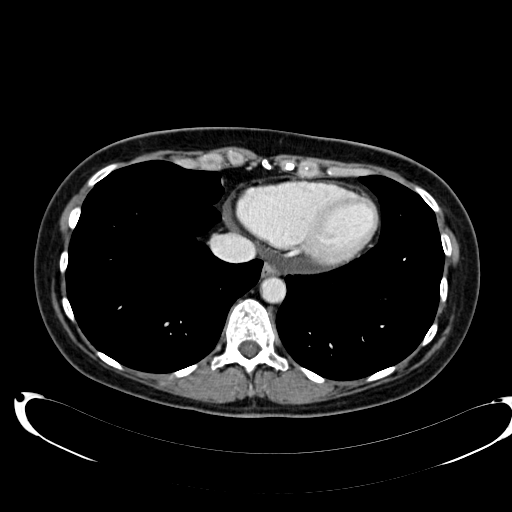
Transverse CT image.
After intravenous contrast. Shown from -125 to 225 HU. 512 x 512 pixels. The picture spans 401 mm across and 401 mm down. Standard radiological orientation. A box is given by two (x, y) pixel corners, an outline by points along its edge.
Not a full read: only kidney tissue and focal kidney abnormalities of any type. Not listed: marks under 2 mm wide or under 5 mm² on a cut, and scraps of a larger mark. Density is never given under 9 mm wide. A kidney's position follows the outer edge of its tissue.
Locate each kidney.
No kidney is on this slice, which lies roughly 6 cm above the level of the kidneys.
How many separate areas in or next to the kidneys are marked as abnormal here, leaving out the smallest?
None.